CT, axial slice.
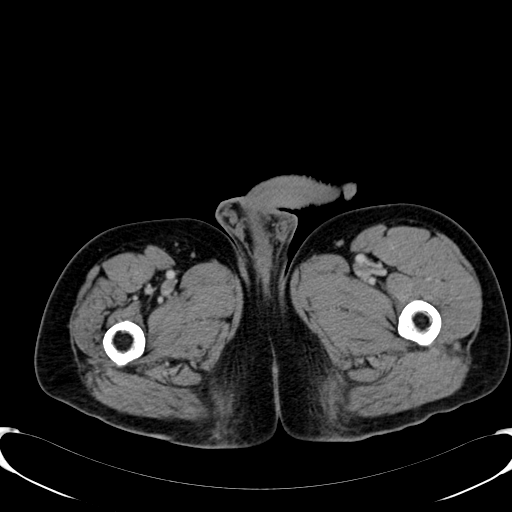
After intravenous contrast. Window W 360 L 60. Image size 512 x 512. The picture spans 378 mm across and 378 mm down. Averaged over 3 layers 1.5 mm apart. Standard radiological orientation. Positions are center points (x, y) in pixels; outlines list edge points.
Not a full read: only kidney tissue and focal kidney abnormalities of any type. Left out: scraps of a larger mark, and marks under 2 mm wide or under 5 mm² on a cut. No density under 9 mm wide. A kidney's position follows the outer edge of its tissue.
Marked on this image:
The slice lies below the level of the kidney, by about 23 cm; no kidney tissue is cut.